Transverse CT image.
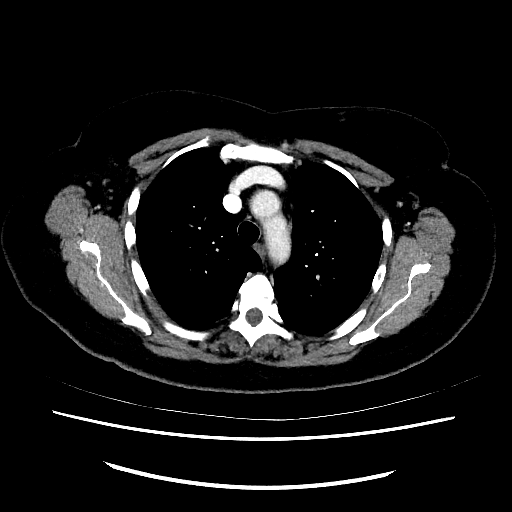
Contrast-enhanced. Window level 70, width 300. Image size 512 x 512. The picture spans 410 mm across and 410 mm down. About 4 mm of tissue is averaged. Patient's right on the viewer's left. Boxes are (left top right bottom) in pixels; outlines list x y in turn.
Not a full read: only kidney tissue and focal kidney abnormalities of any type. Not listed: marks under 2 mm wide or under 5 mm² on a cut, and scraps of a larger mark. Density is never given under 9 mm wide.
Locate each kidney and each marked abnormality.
No kidney is on this slice, which lies roughly 18 cm above the level of the kidneys.